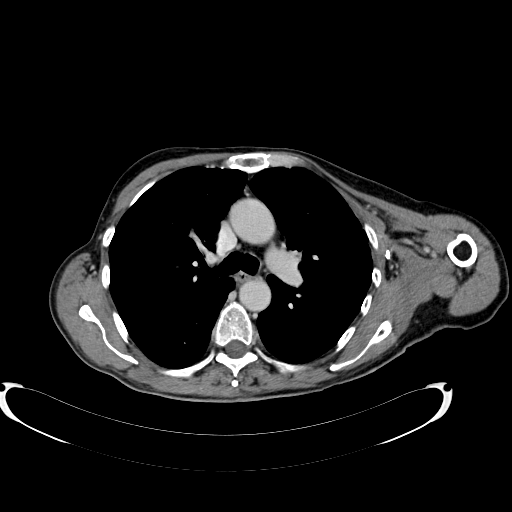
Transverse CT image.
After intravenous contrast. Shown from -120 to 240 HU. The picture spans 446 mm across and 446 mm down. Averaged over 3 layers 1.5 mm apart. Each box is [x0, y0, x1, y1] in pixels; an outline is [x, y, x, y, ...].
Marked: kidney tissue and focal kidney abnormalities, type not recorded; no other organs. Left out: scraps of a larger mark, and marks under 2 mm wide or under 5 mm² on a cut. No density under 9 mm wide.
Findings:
No kidney is on this slice, which lies about 19 cm above the level of the kidneys.